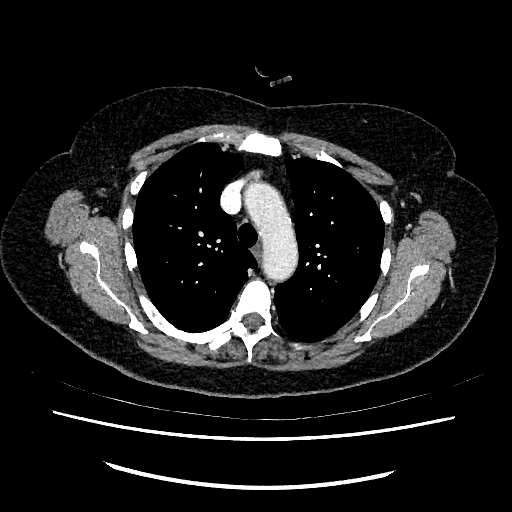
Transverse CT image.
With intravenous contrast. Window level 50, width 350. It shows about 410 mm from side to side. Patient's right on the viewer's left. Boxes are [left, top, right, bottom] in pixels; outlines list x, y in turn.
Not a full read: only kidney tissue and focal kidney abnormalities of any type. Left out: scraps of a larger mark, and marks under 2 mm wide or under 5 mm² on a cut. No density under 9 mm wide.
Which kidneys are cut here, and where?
The slice lies above the level of the kidneys, by roughly 18 cm; no kidney tissue is cut.
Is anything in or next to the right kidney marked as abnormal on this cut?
No.
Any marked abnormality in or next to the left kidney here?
No.